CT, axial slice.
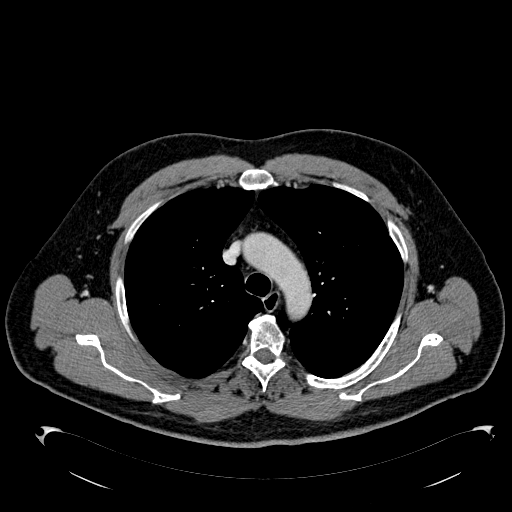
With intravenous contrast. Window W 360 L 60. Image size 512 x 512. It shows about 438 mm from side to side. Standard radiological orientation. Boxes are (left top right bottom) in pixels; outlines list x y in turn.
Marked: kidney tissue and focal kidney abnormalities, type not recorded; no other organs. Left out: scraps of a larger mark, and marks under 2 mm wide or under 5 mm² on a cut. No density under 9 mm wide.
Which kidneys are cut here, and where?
The slice lies above the level of the kidneys, by about 21 cm; no kidney tissue is cut.
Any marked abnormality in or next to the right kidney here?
No.
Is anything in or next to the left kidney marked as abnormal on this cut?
No.